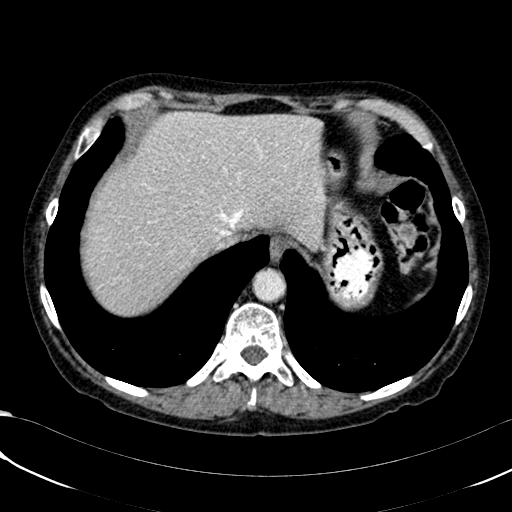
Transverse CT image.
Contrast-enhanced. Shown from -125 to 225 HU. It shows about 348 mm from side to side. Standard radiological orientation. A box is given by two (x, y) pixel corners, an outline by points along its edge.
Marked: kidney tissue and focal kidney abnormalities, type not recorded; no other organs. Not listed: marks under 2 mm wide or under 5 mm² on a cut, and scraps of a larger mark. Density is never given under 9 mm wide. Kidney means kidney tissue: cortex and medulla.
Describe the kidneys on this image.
The slice lies above the level of the kidneys, by roughly 3 cm; no kidney tissue is cut.